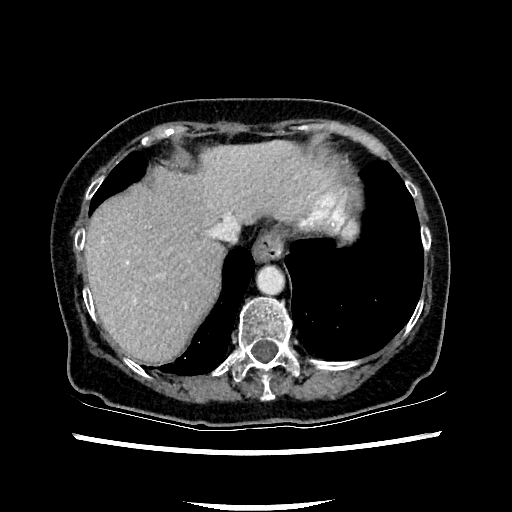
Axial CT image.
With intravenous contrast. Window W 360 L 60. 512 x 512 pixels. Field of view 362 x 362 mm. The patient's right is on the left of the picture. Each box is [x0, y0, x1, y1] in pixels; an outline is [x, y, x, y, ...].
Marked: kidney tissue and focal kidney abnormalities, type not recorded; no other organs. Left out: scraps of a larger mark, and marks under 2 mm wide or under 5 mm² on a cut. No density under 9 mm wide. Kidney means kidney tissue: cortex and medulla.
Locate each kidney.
This slice is about 5 cm above the level of the kidneys and shows no kidney.
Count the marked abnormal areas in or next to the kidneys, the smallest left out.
None.